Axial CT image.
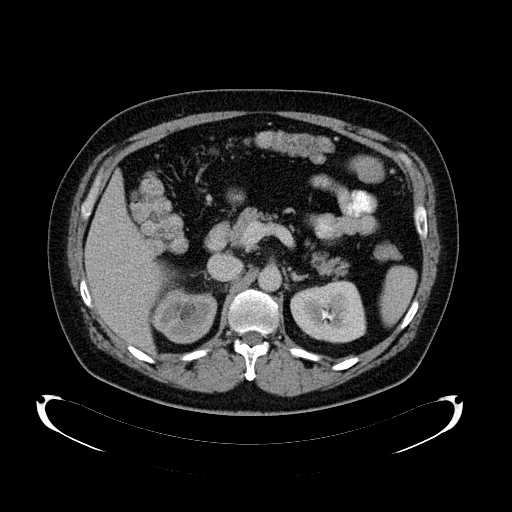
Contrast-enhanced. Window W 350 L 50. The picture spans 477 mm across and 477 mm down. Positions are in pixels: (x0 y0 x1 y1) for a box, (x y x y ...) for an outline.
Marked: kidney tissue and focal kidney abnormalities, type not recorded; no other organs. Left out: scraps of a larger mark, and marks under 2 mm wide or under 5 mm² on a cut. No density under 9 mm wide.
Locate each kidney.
The right renal parenchyma is at (151 289 219 346), cut through its upper pole. Left kidney (289 280 366 345); the slice crosses its upper pole.
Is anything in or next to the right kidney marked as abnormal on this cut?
No. No focal abnormality is marked in the right kidney on this image.
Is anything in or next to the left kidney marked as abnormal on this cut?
No. No lesion is recorded in the left kidney on this cut.